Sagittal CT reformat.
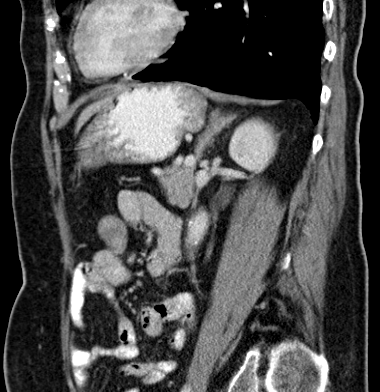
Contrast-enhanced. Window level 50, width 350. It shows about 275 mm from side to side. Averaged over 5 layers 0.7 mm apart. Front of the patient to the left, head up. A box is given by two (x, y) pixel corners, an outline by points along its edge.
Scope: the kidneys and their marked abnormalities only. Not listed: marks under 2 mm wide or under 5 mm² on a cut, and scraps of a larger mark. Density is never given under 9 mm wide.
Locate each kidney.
Left kidney tissue: outline (250, 119) (256, 119) (269, 126) (274, 130) (276, 135) (276, 147) (274, 149) (274, 155) (269, 163) (263, 169) (260, 170) (246, 170) (237, 164) (229, 154) (231, 137) (234, 130).
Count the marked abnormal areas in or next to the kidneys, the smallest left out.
None.
The left kidney shows no marked focal lesion here.